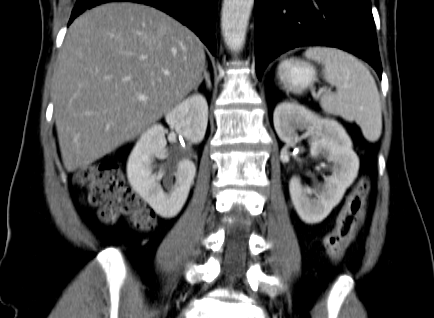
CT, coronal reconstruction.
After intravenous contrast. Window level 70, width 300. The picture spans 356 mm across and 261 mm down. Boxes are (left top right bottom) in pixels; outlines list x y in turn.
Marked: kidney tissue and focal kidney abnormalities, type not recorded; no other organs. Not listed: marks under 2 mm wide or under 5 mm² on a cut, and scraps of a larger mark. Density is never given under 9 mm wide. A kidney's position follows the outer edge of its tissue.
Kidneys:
Right kidney tissue: in two parts, outline (160 124 165 127 166 150 153 163 153 171 158 178 164 191 167 193 175 181 180 161 192 161 195 167 195 175 191 182 191 188 189 190 185 202 178 214 172 218 163 218 157 214 134 189 129 181 128 176 128 162 138 139 147 130) and outline (194 95 201 95 205 99 208 106 208 121 204 137 196 143 191 142 171 128 169 128 167 122 168 115 175 107). The left renal parenchyma is at (272 100 361 226).
No focal abnormality is marked in either kidney on this image.